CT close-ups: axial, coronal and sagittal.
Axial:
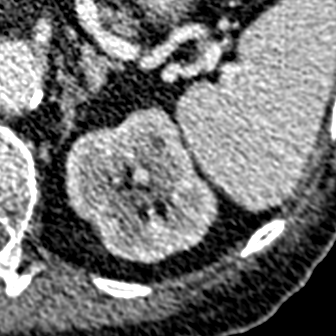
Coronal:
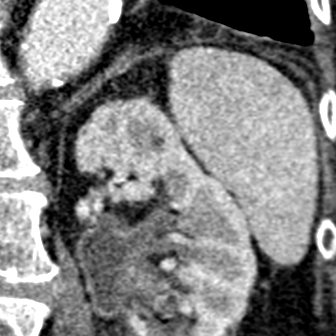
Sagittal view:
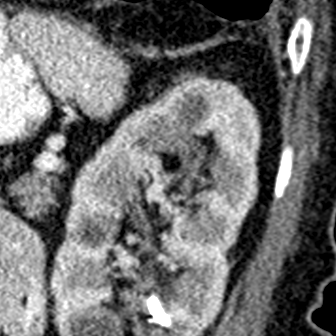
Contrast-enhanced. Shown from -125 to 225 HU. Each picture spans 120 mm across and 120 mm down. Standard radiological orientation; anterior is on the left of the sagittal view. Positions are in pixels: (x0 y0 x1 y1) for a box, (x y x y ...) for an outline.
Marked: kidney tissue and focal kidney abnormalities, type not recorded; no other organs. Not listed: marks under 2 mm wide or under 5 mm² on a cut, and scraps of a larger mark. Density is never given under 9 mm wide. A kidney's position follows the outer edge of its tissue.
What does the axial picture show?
Left kidney tissue: (64 106 219 267); the slice crosses its upper pole.
| Finding | Site and notes | Size | Density | Location |
|---|---|---|---|---|
| lesion, left kidney | smaller than 5 mm in this plane | - | - | (151 135 165 151) |
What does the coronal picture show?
Left kidney (74 96 261 335) (partly outside the picture).
| Finding | Site and notes | Size | Density | Location |
|---|---|---|---|---|
| lesion, left kidney | smaller than 5 mm in this plane | - | - | (153 136 165 146) |
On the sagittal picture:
Left kidney tissue: outline (192 74 205 75 211 79 229 83 252 107 260 127 260 147 258 151 258 193 239 228 237 237 230 250 228 258 230 268 224 290 224 302 222 306 209 328 201 335 135 335 137 331 150 326 164 325 167 321 168 310 171 304 169 293 170 284 180 270 180 268 169 255 165 247 165 241 175 219 182 212 193 211 196 208 199 199 211 185 213 175 212 163 216 145 214 136 207 133 179 149 166 150 160 153 157 157 162 167 161 175 157 179 148 178 145 181 139 189 137 199 126 208 122 216 120 231 114 241 111 253 111 264 105 282 105 303 118 317 120 326 116 327 114 322 107 319 78 318 73 319 70 322 71 335 61 335 56 328 56 300 50 286 50 280 59 249 65 241 65 228 69 220 71 197 77 179 86 165 99 150 114 137 125 121 139 110 159 100 186 76) (partly outside the picture).
| Finding | Site and notes | Size | Density | Location |
|---|---|---|---|---|
| lesion, left kidney | cut off by the picture's edge | - | - | outline (82 317 93 317 111 320 115 322 117 329 121 332 121 335 71 335 70 334 71 329 70 320) |
| lesion, left kidney | anterior interpolar region | 10 x 8 mm | - | outline (84 221 93 221 99 224 105 237 104 242 101 245 99 246 89 246 79 239 78 237 78 227) |
| lesion, left kidney | under 5 mm on this cut | - | - | (135 136 149 147) |
| lesion, left kidney | upper pole | 14 x 11 mm | - | outline (186 95 205 95 207 97 210 105 210 114 206 116 198 125 191 128 181 127 175 123 175 111 180 107 181 102) |
Axial (151 135 165 151), coronal (153 136 165 146) and sagittal (135 136 149 147) show the same lesion: left kidney, anterior upper pole, under 5 mm on the axial cut.